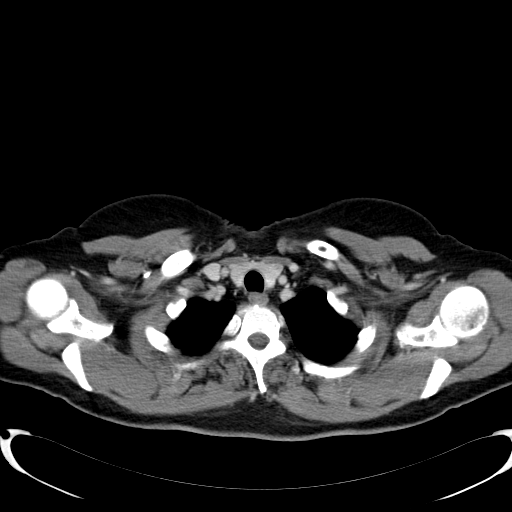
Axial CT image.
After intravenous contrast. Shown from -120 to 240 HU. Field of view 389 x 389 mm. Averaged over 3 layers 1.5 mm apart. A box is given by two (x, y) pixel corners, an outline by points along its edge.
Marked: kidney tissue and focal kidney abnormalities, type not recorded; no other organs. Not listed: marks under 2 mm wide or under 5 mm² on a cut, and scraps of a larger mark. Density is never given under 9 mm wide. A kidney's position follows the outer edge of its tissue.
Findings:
This slice is roughly 24 cm above the level of the kidneys and shows no kidney.